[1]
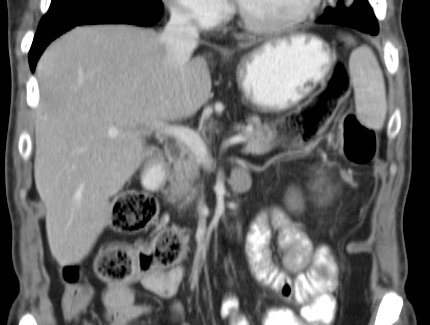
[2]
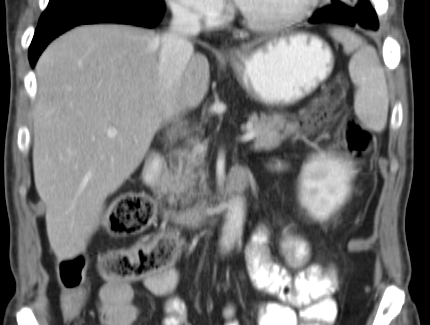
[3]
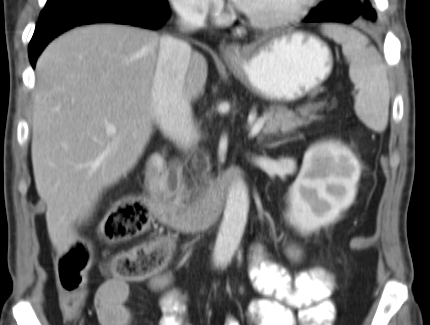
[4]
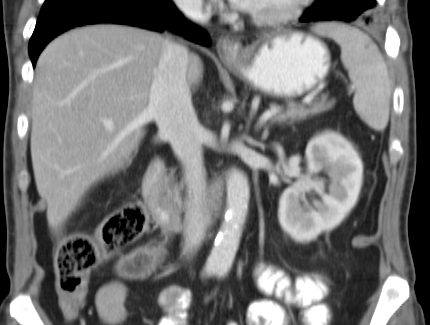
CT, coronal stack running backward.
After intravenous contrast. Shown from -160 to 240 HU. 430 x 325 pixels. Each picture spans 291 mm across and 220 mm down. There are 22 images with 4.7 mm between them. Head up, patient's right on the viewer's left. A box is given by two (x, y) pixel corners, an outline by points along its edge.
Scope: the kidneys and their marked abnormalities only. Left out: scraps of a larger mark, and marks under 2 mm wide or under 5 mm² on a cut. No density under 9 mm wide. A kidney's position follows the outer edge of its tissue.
Left kidney: first seen on image 2. Image 4: left kidney (276, 130)-(364, 245). No lesion is marked on images 1 to 4.
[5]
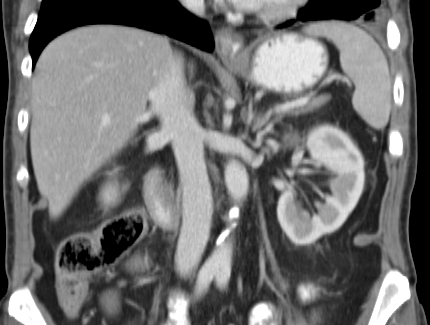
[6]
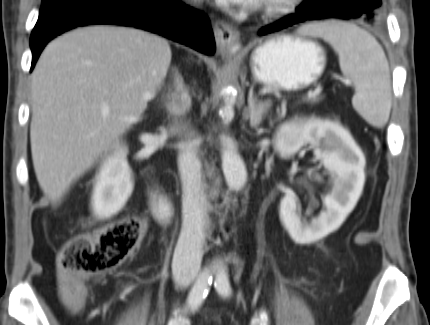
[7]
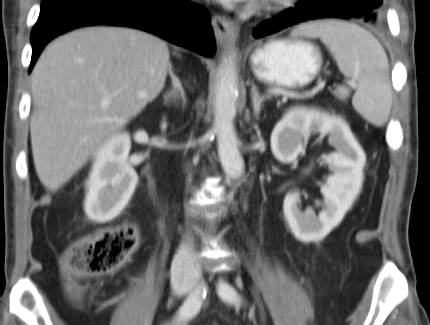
The right kidney comes into view on image 5. On image 6, right kidney (90, 146)-(135, 222) and left kidney (274, 116)-(367, 248). No lesion is marked on images 5 to 7.
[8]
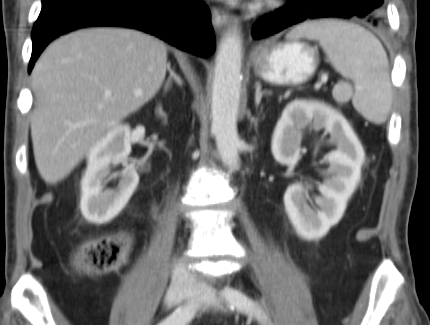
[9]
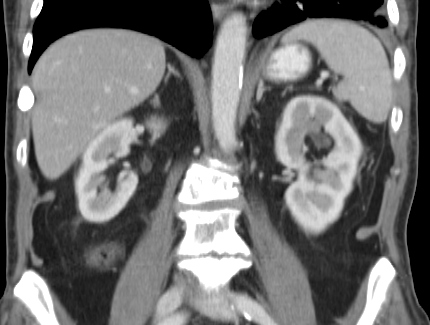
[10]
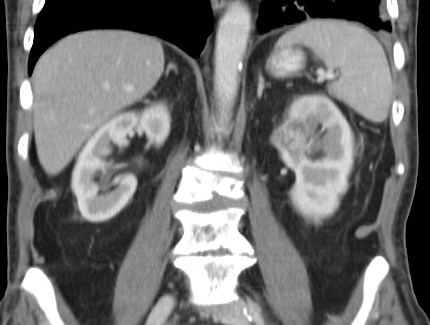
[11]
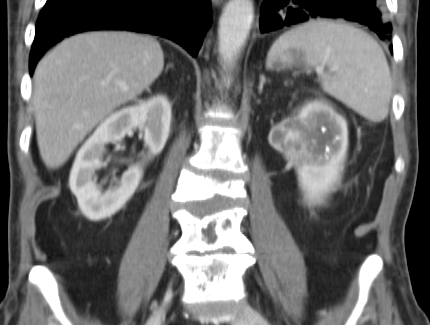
Image 11: right kidney (67, 94)-(174, 223) and left kidney outline (318, 101) (326, 101) (339, 114) (346, 124) (346, 129) (348, 133) (348, 149) (343, 175) (341, 178) (341, 183) (330, 194) (326, 201) (313, 206) (305, 201) (304, 195) (299, 184) (297, 171) (291, 165) (291, 163) (286, 160) (285, 153) (304, 153) (305, 154) (303, 157) (311, 163) (325, 163) (326, 160) (337, 151) (341, 143) (341, 139) (339, 134) (342, 131) (339, 126) (330, 120) (329, 116) (322, 117) (316, 120) (292, 120) (286, 118) (291, 113) (303, 108) (307, 104) (313, 104). The left kidney shows a lesion that goes on past image 11.
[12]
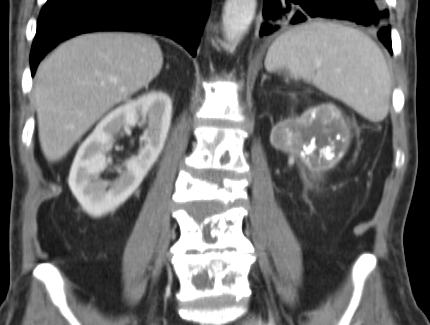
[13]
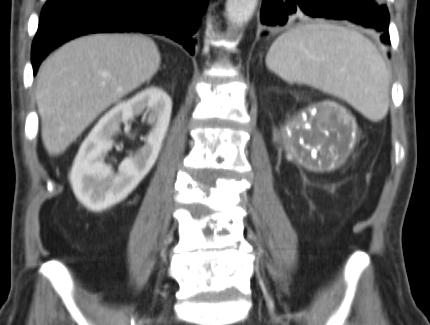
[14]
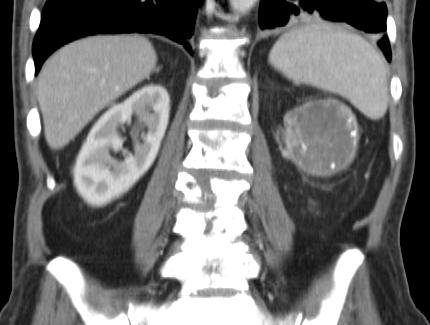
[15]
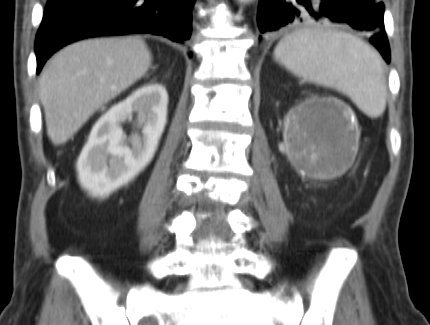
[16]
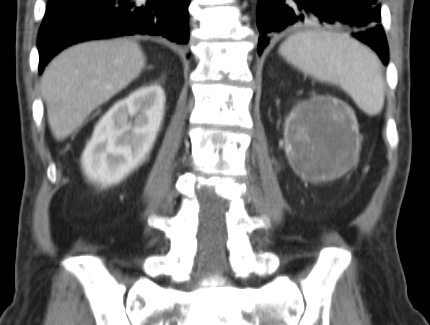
On image 12, right kidney (67, 90)-(174, 219) and left kidney outline (291, 154) (294, 154) (296, 158) (312, 168) (319, 168) (320, 169) (328, 168) (328, 171) (323, 174) (325, 176) (323, 178) (310, 177) (308, 176) (309, 174) (307, 173) (305, 169) (301, 169) (297, 165) (290, 155). The left kidney shows a lesion that goes on past image 16. The left kidney ends on image 12.
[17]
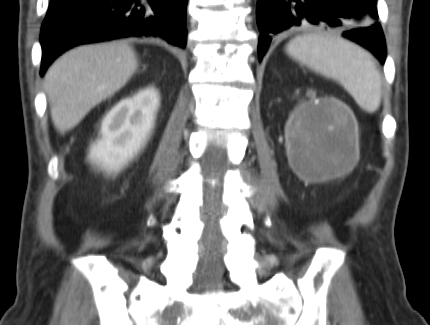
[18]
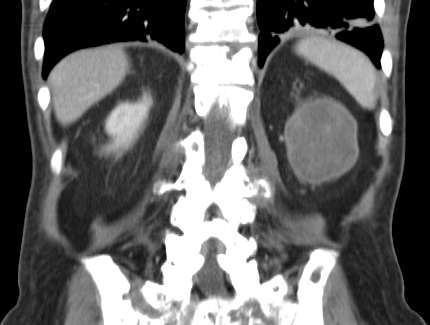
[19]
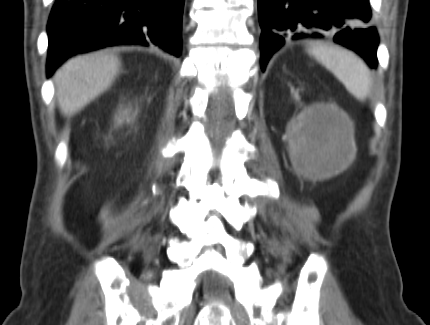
Image 18: right kidney (104, 95)-(152, 152). A lesion on the left continues beyond image 19. Right kidney: last seen on image 18.
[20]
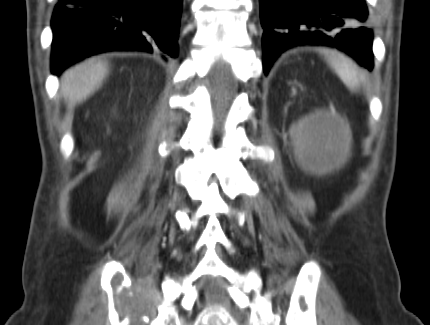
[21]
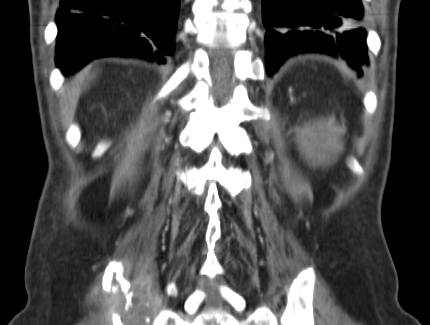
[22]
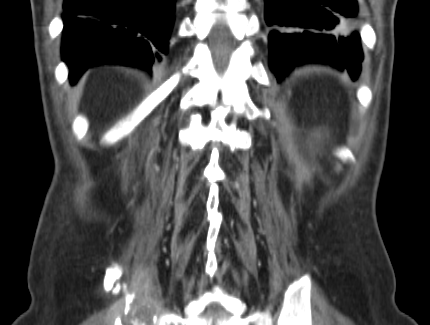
60 by 55 mm lesion of the left kidney, seen from image 9 to 22; on image 16 it is at outline (315, 95) (330, 95) (343, 102) (346, 102) (353, 109) (355, 116) (358, 120) (358, 129) (360, 131) (360, 148) (358, 150) (359, 159) (357, 161) (357, 165) (342, 177) (339, 177) (332, 181) (305, 181) (290, 167) (290, 163) (285, 154) (286, 141) (284, 133) (286, 129) (285, 122) (288, 118) (287, 116) (299, 102) (307, 102); attenuation near 40 HU.
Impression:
The right kidney measures about 11 cm from pole to pole (tissue volume about 130 mL), with no marked lesions.
The left kidney has about 120 mL of tissue and one marked lesion.